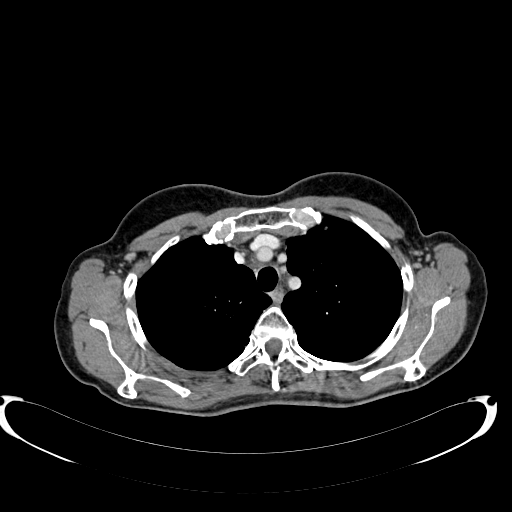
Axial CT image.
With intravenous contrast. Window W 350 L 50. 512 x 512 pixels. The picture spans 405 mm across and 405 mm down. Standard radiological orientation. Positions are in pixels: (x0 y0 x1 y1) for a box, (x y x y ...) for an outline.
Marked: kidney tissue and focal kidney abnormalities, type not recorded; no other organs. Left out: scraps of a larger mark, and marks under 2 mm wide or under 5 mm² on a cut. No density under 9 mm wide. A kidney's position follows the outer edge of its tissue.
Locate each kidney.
No kidney is on this slice, which lies roughly 21 cm above the level of the kidney.
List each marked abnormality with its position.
None.